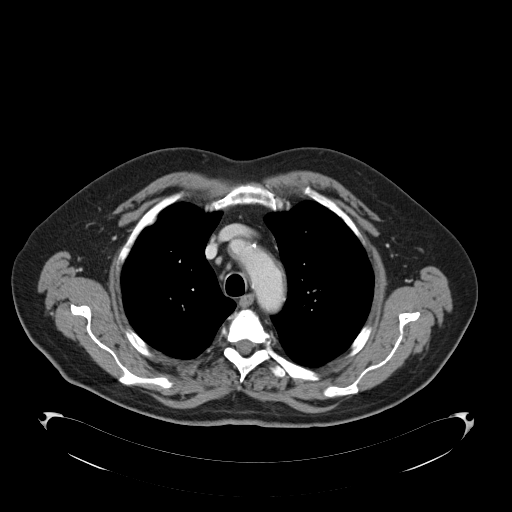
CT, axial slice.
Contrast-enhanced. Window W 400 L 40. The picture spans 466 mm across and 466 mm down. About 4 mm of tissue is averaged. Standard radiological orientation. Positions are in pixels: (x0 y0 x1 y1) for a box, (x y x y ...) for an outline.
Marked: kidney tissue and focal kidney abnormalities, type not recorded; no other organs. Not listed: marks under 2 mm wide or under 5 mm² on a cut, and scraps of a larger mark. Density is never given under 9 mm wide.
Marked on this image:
The slice lies above the level of the kidneys, by roughly 25 cm; no kidney tissue is cut.